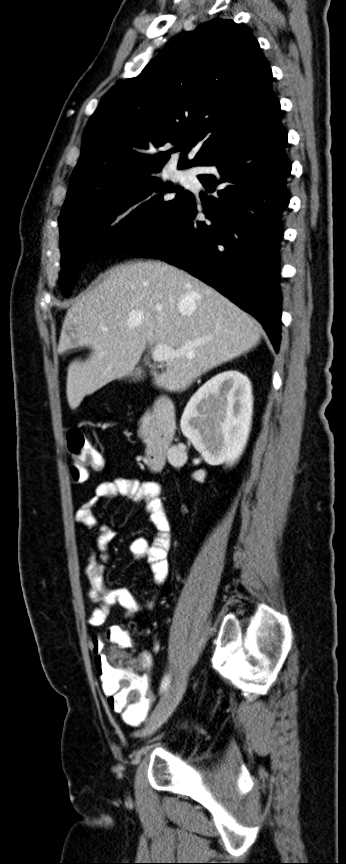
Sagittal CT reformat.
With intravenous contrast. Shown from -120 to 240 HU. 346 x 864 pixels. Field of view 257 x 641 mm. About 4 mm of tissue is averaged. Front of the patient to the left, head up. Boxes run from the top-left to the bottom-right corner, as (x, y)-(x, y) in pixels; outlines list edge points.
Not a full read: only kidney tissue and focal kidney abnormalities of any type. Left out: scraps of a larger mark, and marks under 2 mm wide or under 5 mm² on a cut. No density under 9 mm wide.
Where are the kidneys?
Right kidney (177, 369)-(256, 471).
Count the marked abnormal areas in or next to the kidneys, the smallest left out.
None.
No focal abnormality is marked in the right kidney on this image.